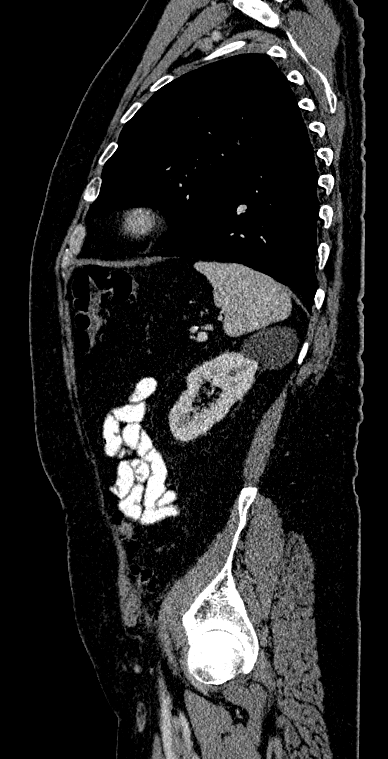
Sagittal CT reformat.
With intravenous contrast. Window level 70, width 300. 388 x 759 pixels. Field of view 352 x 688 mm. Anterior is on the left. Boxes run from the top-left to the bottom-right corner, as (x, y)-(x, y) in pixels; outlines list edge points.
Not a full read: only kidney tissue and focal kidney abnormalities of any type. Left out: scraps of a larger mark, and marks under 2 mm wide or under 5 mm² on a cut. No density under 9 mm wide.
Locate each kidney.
Left kidney tissue: outline (228, 352) (240, 353) (249, 359) (252, 359) (257, 362) (258, 367) (254, 375) (255, 381) (252, 387) (230, 408) (227, 414) (210, 429) (193, 440) (179, 441) (176, 439) (169, 427) (169, 417) (172, 407) (180, 395) (188, 387) (187, 378) (189, 372) (204, 362) (212, 360) (217, 356).
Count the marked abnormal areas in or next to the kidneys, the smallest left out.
One.
53 x 39 mm focal lesion of the left kidney, posterior part, outline (274, 326) (284, 326) (294, 329) (298, 340) (296, 352) (293, 358) (282, 367) (271, 370) (269, 368) (265, 369) (260, 361) (248, 359) (243, 355) (240, 349) (245, 341) (249, 340) (251, 336) (261, 328) (268, 328); average density 0 HU, near water density.